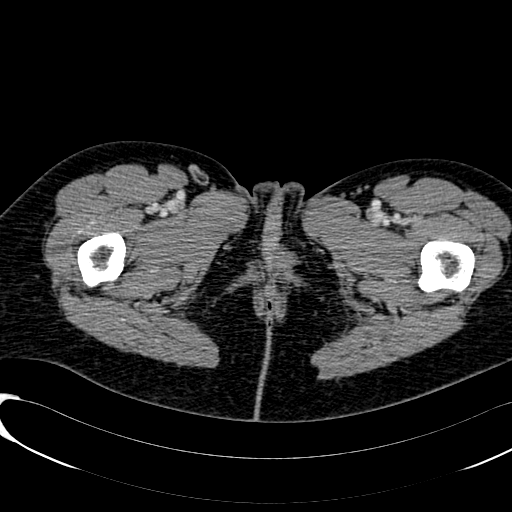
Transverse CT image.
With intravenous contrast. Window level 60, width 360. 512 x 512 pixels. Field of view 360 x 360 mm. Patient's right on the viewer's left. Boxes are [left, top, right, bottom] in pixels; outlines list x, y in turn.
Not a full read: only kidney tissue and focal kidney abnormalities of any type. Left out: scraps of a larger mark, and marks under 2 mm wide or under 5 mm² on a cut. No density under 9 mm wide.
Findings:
The slice lies below the level of the kidneys, by roughly 23 cm; no kidney tissue is cut.